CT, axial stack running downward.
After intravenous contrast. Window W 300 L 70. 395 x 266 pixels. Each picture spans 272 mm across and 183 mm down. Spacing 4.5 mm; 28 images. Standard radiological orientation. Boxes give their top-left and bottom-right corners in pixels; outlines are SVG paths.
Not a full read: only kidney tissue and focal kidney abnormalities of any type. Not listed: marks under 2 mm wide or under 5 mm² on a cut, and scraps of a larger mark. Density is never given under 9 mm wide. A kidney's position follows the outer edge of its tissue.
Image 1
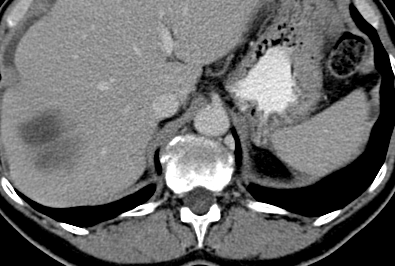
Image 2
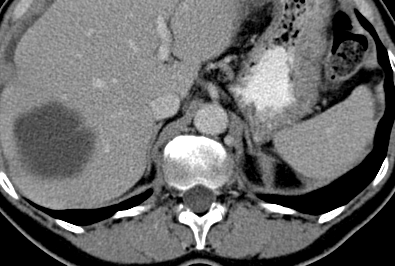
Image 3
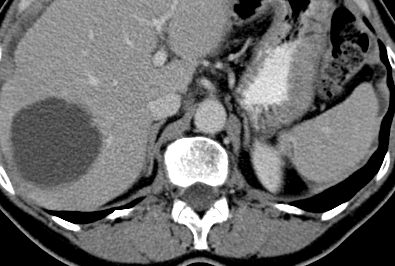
Left kidney: first seen on image 2. Image 3: left kidney x1=250 y1=142 x2=284 y2=194. The left kidney has an abnormality of 6 x 5 mm, upper pole, seen on image 2, x1=262 y1=174 x2=273 y2=185.
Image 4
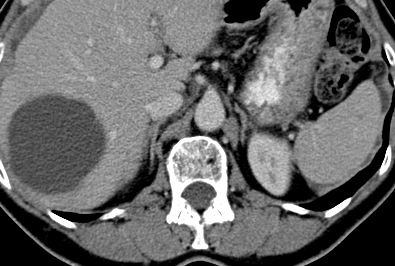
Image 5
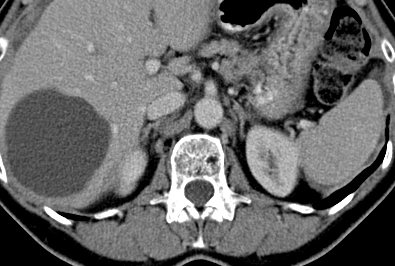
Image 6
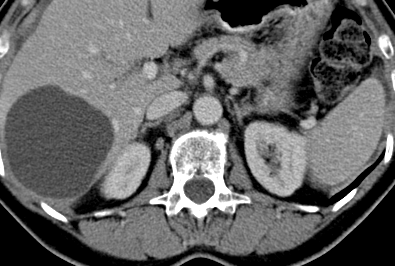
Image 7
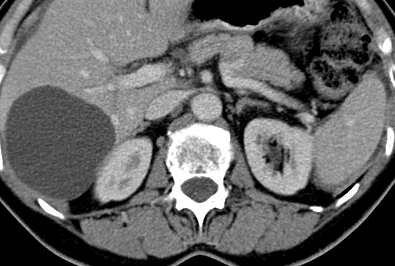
The right kidney comes into view on image 5. On image 4, left kidney x1=247 y1=133 x2=293 y2=197. Images 4 to 7: no abnormality recorded.
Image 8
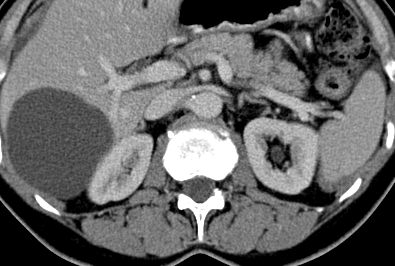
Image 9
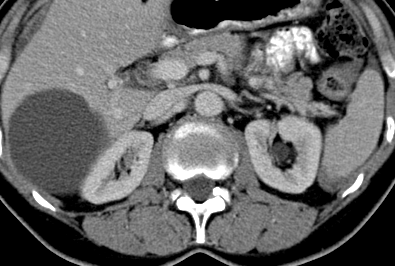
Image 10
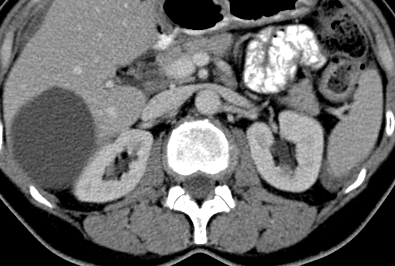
Image 9: right kidney x1=79 y1=130 x2=155 y2=206 and left kidney x1=243 y1=114 x2=324 y2=195. Images 8 to 10: no abnormality recorded.
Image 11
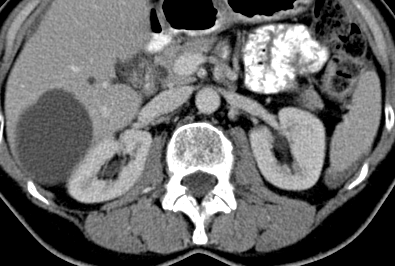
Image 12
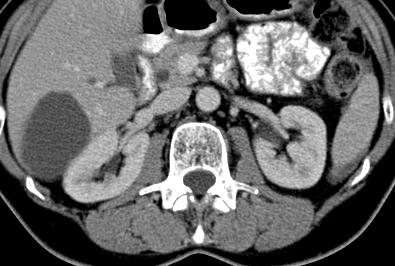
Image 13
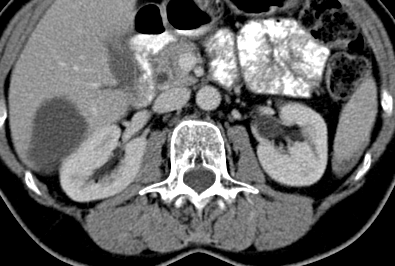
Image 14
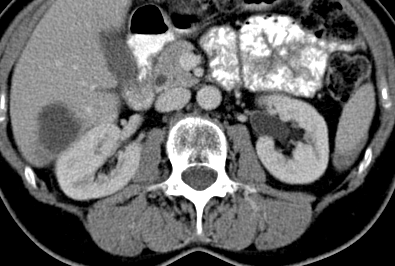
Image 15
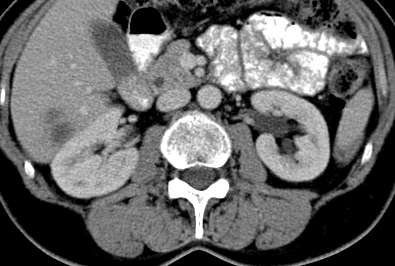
On image 11, right kidney x1=67 y1=128 x2=153 y2=205 and left kidney x1=247 y1=106 x2=327 y2=192. No abnormality is marked on images 11 to 15.
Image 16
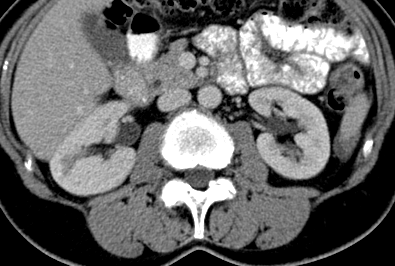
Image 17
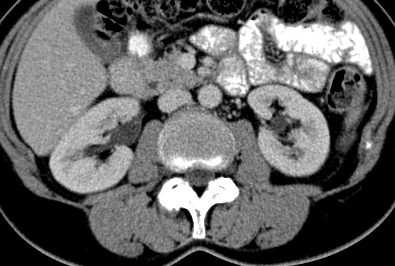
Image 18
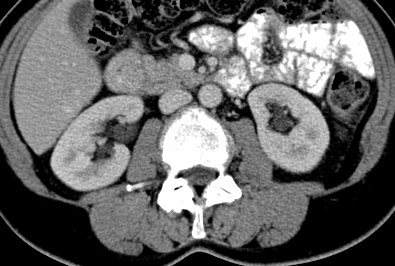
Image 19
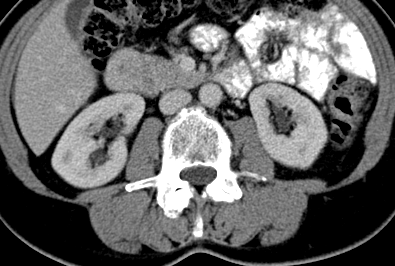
On image 19, right kidney x1=50 y1=91 x2=147 y2=189 and left kidney x1=247 y1=80 x2=330 y2=170. No abnormality is marked on images 16 to 19.
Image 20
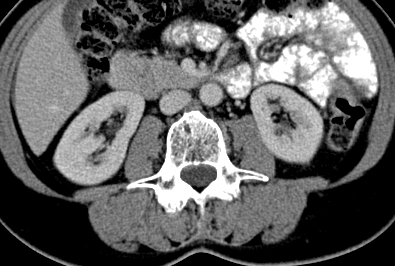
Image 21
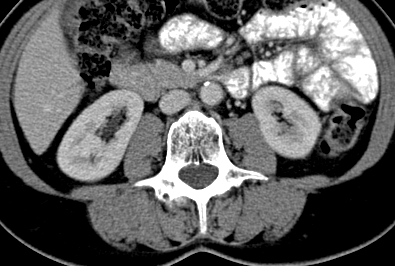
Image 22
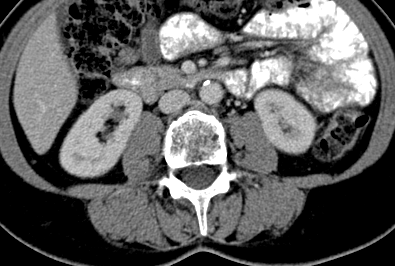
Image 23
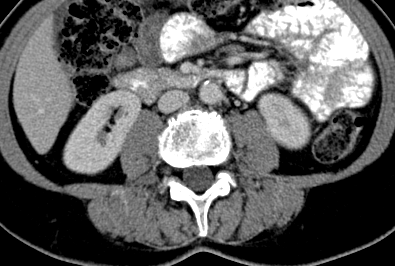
Image 20: right kidney x1=52 y1=89 x2=146 y2=186 and left kidney x1=249 y1=82 x2=325 y2=165. No abnormality is marked on images 20 to 23.
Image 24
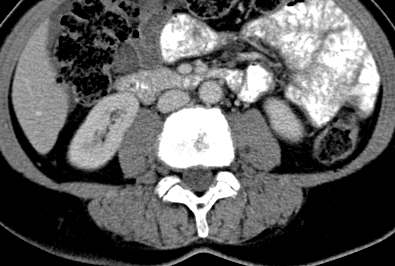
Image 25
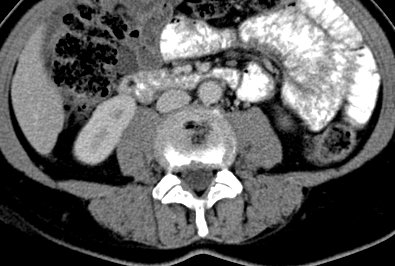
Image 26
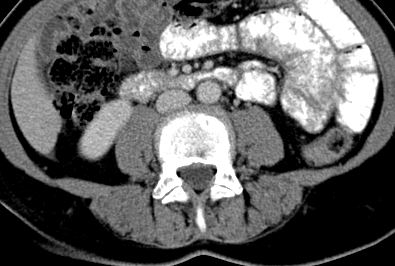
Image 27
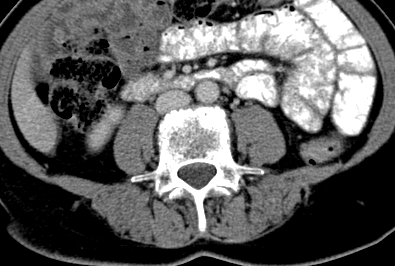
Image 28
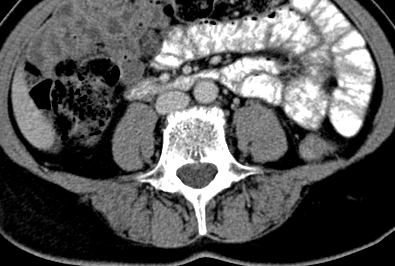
Images 24 to 28: no abnormality recorded. The left kidney ends on image 24. The right kidney ends on image 27.
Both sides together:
The right kidney measures about 11.5 cm from pole to pole (tissue volume about 160 mL), with no marked abnormalities.
Left kidney: about 11.5 cm long, about 150 mL of kidney tissue, one marked abnormality.